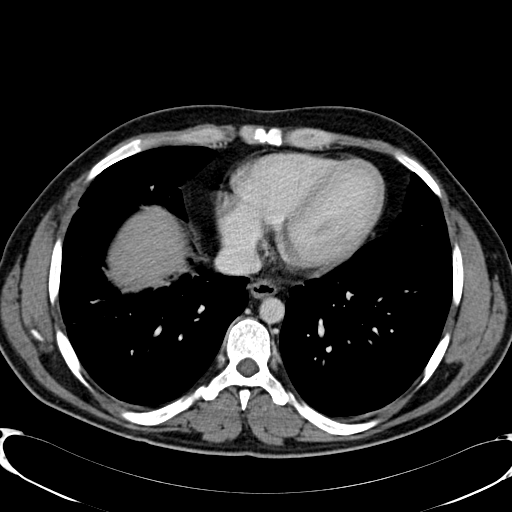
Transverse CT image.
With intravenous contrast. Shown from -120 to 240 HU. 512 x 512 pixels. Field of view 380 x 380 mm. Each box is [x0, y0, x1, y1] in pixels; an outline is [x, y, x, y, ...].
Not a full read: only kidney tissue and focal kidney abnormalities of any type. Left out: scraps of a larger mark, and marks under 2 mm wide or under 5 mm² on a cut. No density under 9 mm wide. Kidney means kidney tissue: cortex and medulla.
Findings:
No kidney is on this slice, which lies about 7 cm above the level of the kidneys.